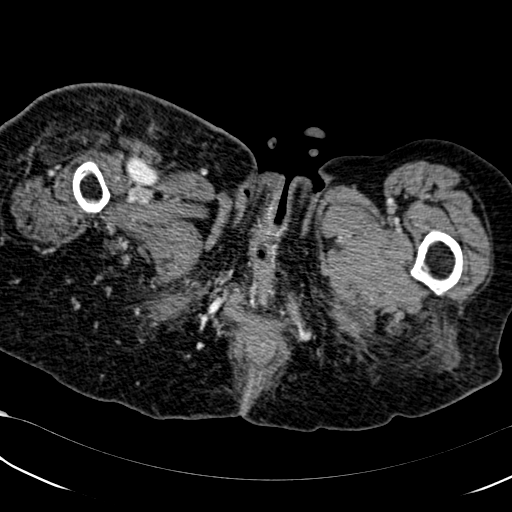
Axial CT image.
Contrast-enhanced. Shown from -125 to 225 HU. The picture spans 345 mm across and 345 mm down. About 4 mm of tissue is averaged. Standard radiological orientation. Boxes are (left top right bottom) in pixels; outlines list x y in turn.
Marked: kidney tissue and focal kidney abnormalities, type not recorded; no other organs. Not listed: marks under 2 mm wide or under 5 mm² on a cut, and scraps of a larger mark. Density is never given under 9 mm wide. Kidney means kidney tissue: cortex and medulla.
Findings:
The slice lies below the level of the kidney, by about 26 cm; no kidney tissue is cut.